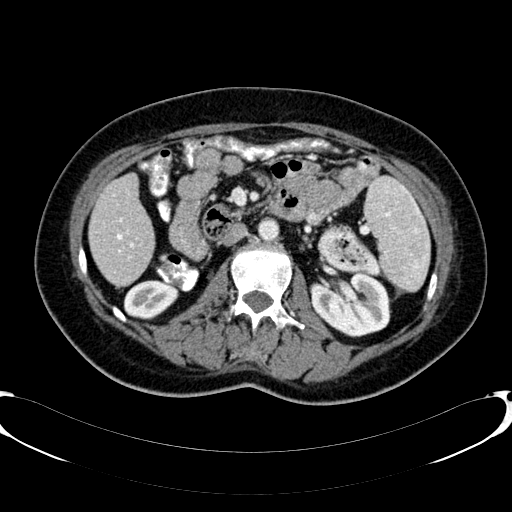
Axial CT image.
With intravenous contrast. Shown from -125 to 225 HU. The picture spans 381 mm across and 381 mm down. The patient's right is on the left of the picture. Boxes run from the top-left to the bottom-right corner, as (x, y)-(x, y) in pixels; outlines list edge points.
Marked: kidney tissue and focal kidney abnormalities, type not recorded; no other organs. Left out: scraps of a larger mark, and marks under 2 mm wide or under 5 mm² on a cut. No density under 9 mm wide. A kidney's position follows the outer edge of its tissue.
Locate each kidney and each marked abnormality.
Right kidney (123, 279)-(180, 321); the slice crosses its lower pole. Left kidney (309, 272)-(392, 338), cut through its interpolar region.
No focal abnormality is marked in either kidney on this image.